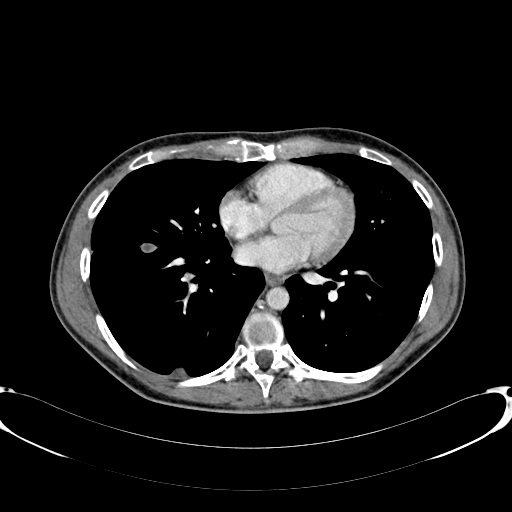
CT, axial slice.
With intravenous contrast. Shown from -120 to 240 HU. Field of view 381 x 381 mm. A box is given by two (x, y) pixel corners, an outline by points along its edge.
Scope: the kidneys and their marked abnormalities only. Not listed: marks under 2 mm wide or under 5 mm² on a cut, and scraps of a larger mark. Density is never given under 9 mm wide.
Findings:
No kidney is on this slice, which lies about 9 cm above the level of the kidneys.